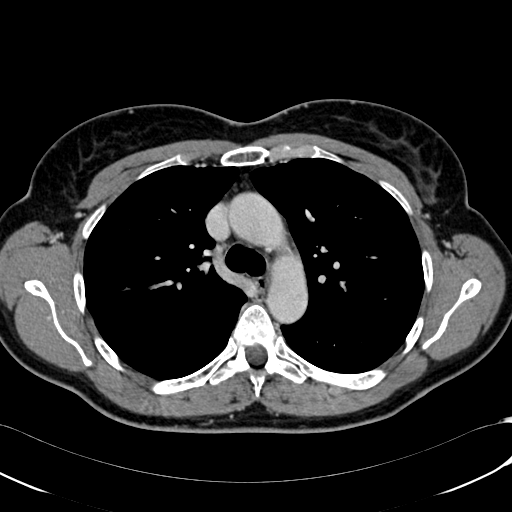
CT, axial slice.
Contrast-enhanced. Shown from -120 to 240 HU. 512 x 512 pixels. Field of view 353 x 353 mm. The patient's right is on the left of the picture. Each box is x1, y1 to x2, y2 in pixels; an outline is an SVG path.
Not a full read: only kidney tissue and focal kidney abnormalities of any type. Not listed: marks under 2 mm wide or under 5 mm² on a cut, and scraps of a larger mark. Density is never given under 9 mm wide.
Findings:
This slice is roughly 18 cm above the level of the kidneys and shows no kidney.